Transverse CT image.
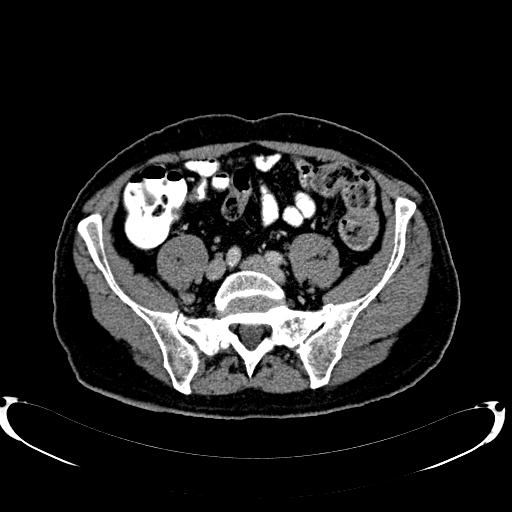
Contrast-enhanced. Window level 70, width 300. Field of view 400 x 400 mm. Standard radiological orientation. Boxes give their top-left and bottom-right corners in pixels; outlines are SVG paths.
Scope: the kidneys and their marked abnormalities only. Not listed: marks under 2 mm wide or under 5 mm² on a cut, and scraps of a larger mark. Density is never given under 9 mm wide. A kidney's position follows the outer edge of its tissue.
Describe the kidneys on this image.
The slice lies below the level of the kidneys, by about 7 cm; no kidney tissue is cut.